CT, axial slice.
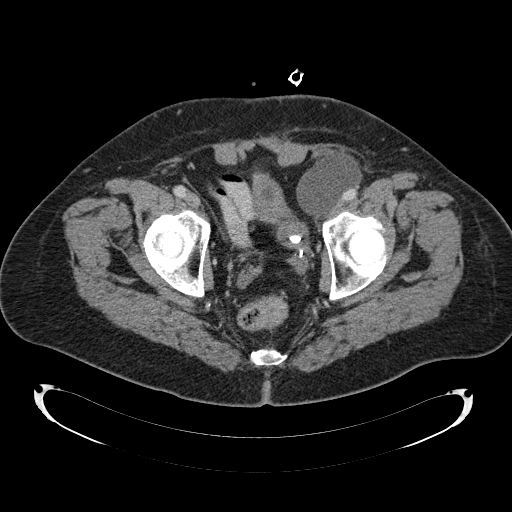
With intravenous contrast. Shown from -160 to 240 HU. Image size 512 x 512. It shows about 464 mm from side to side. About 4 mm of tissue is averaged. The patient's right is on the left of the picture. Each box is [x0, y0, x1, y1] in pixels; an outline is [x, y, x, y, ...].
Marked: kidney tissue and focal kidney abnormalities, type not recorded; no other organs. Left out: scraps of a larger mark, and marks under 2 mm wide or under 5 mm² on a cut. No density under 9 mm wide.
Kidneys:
This slice is roughly 17 cm below the level of the kidneys and shows no kidney.